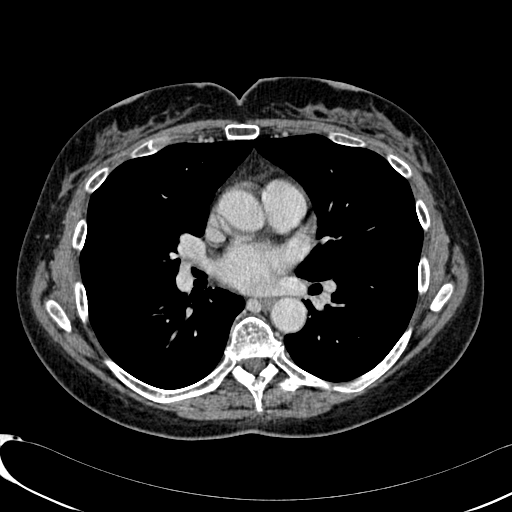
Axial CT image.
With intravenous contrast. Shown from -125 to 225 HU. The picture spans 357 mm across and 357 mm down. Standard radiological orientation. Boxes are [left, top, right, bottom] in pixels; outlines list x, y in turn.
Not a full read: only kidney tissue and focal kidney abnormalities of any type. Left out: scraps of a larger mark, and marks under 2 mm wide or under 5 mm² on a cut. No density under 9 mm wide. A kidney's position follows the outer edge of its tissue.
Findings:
No kidney is on this slice, which lies roughly 13 cm above the level of the kidneys.